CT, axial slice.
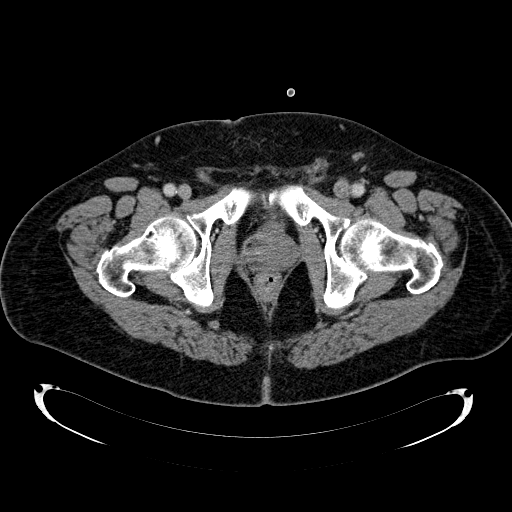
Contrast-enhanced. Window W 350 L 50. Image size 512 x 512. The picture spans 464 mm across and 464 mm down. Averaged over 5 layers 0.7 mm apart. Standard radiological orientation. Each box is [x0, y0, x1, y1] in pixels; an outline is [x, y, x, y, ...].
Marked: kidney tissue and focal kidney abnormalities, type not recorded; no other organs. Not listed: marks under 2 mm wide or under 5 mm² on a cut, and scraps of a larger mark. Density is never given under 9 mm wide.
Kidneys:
No kidney is on this slice, which lies about 20 cm below the level of the kidneys.